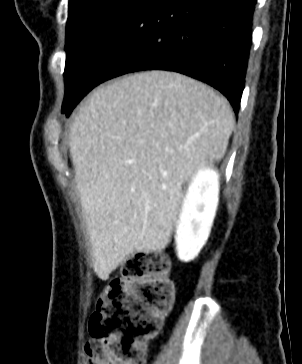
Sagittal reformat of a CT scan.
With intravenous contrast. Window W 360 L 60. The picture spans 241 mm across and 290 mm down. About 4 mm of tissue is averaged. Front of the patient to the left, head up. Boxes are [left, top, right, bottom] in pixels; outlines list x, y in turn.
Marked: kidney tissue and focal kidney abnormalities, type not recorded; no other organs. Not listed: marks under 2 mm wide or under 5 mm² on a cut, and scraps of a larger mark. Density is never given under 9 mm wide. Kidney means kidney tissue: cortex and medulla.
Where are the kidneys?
The right renal parenchyma is at [174, 166, 222, 264].
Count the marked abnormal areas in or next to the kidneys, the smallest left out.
None.
No focal abnormality is marked in the right kidney on this image.